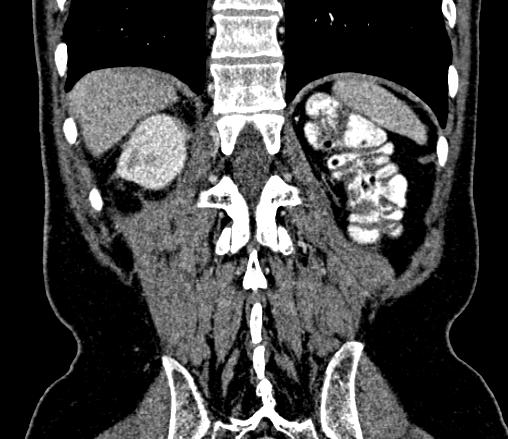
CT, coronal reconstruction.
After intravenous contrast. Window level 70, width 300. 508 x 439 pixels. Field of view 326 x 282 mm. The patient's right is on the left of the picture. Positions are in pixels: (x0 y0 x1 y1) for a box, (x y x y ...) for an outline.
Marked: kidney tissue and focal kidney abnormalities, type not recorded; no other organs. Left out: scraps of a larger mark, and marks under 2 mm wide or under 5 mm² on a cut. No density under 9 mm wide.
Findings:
The right renal parenchyma is at (114 115 190 188). The left kidney is not seen on this cut.
No focal lesion is recorded in the right kidney on this cut.